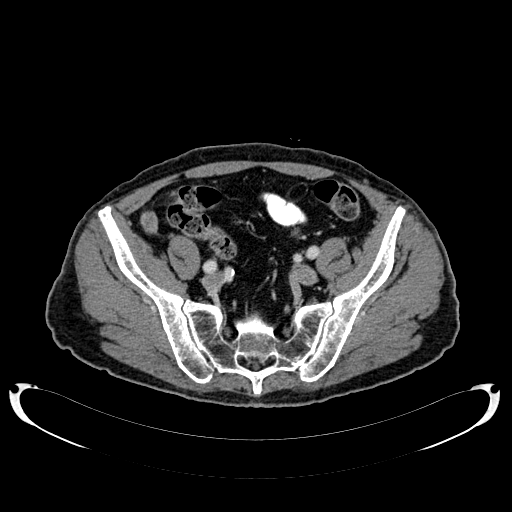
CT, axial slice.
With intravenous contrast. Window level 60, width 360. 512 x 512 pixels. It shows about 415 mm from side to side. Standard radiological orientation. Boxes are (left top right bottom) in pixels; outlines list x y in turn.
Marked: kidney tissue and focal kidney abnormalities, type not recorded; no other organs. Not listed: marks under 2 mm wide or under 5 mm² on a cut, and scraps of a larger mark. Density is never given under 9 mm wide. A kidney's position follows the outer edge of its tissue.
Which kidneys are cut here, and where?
This slice is roughly 10 cm below the level of the kidneys and shows no kidney.
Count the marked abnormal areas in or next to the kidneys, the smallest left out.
None.